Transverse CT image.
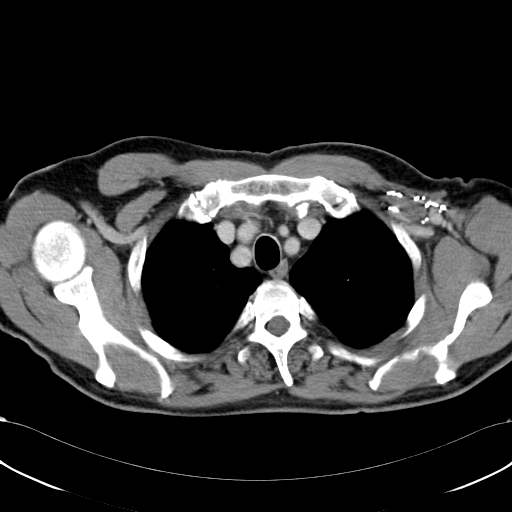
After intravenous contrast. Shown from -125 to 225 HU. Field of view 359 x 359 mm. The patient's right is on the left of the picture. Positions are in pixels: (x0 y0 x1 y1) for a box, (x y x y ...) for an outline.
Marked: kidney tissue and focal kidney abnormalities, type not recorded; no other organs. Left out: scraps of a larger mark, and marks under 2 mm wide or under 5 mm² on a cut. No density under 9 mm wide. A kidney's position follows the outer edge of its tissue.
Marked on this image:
No kidney is on this slice, which lies roughly 25 cm above the level of the kidneys.